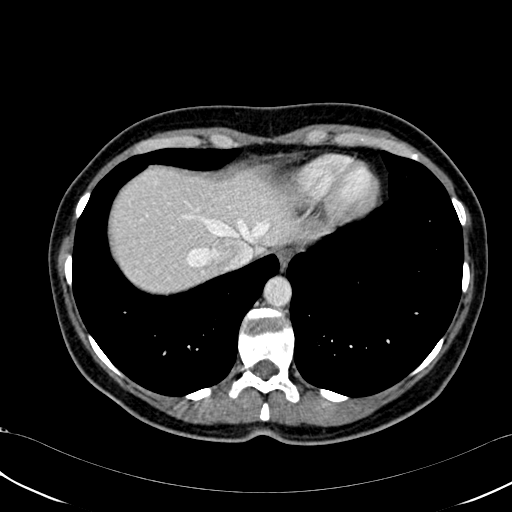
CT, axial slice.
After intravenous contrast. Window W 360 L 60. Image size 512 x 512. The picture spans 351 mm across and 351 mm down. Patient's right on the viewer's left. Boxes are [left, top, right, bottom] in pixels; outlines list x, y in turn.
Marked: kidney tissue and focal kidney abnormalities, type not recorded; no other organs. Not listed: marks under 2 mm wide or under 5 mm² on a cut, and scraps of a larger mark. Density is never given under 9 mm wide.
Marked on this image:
The slice lies above the level of the kidneys, by roughly 3 cm; no kidney tissue is cut.